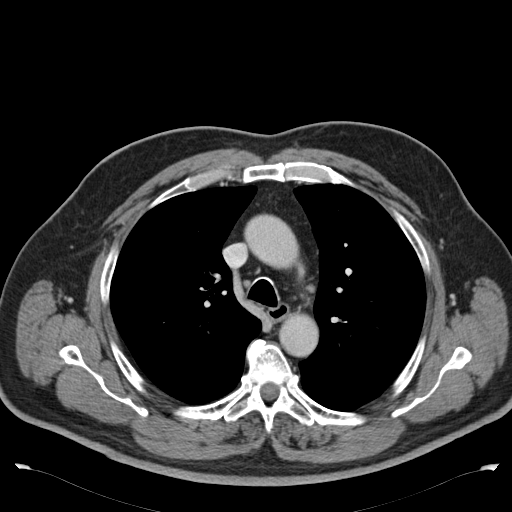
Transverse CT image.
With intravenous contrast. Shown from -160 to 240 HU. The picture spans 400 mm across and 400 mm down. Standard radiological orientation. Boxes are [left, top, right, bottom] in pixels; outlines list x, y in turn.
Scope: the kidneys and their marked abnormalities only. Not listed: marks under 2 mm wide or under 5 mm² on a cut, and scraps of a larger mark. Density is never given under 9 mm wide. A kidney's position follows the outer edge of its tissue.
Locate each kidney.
The slice lies above the level of the kidneys, by roughly 18 cm; no kidney tissue is cut.
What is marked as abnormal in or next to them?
None.